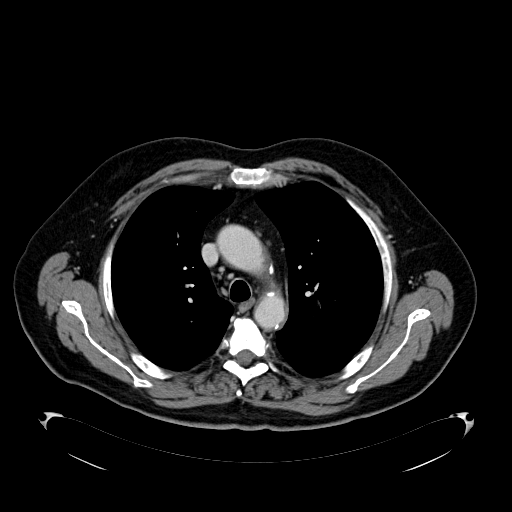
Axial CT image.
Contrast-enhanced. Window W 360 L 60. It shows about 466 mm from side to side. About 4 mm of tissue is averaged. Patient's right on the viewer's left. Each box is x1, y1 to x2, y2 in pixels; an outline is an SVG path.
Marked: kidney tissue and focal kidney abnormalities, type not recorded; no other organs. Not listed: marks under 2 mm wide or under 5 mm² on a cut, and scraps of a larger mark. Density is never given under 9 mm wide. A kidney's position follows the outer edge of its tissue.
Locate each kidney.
No kidney is on this slice, which lies about 23 cm above the level of the kidneys.
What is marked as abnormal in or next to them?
None.